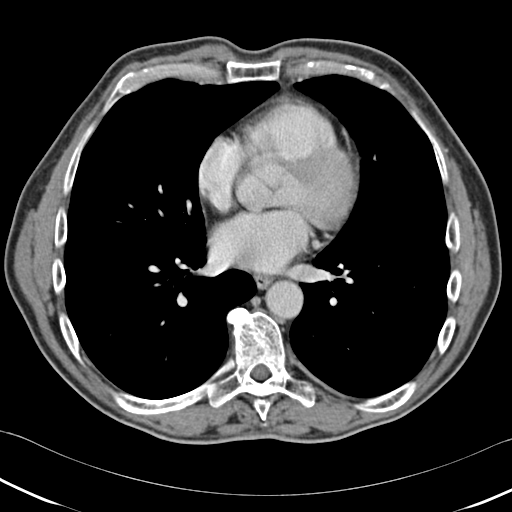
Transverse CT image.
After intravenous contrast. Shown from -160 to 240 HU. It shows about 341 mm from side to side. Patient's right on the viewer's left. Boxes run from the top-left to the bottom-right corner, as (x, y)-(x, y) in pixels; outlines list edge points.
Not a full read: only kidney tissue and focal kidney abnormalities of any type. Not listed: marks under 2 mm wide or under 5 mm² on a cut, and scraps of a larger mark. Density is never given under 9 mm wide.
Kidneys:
The slice lies above the level of the kidneys, by about 9 cm; no kidney tissue is cut.